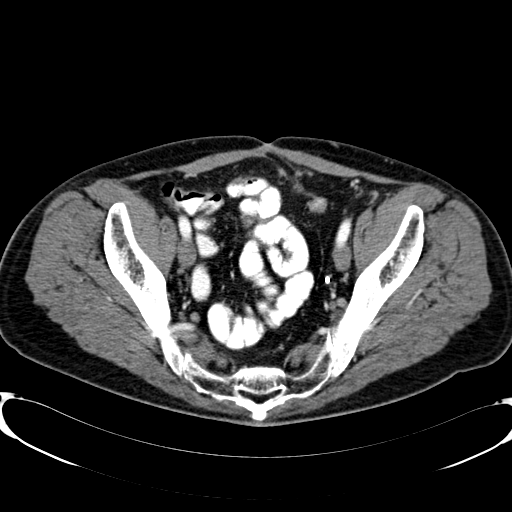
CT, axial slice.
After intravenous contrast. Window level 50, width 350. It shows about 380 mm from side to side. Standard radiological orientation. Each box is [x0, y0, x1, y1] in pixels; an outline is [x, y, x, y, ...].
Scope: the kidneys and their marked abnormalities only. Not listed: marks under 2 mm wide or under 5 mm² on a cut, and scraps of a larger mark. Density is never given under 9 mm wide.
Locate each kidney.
No kidney is on this slice, which lies about 14 cm below the level of the kidneys.
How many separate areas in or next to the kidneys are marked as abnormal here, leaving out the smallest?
None.